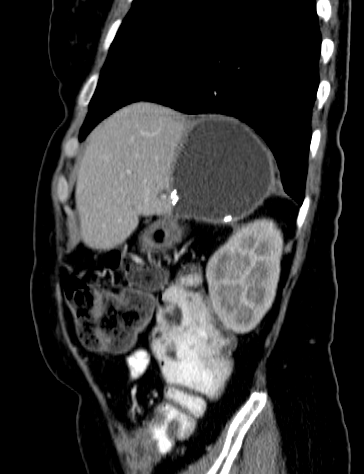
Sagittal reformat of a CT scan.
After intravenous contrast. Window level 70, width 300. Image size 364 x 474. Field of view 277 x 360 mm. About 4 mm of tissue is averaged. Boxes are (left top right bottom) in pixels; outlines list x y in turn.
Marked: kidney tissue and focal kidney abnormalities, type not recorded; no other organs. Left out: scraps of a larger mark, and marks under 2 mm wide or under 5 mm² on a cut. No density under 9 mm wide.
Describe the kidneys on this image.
The right renal parenchyma is at (204 218 285 335).
The right kidney shows no marked focal abnormality here.